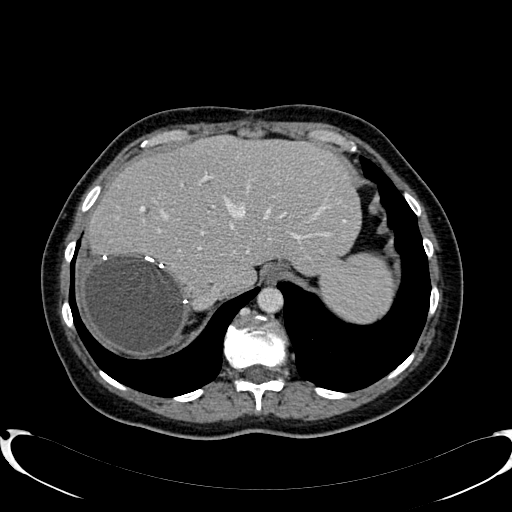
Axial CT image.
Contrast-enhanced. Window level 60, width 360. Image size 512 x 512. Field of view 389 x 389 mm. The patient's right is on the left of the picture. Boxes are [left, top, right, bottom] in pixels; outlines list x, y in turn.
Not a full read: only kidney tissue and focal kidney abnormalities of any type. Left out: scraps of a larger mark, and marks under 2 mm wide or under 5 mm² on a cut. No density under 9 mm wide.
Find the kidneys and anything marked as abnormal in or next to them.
No kidney is on this slice, which lies less than 3 cm above the level of the kidneys.